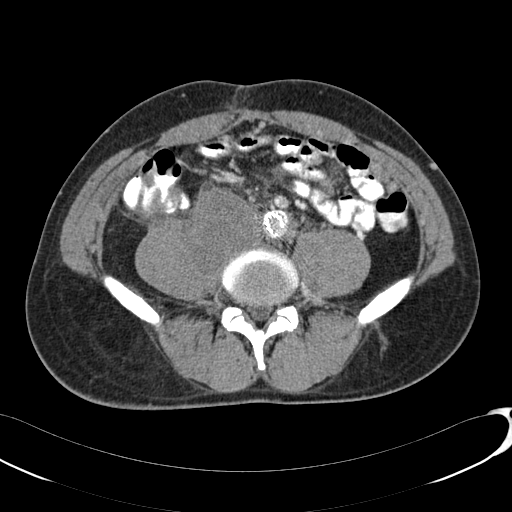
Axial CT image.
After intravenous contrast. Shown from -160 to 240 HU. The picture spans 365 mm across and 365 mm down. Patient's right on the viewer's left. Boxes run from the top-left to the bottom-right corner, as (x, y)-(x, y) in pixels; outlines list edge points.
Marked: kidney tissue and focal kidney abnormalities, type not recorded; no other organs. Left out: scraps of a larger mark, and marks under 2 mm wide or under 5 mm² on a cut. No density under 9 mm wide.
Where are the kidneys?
The slice lies below the level of the kidneys, by roughly 4 cm; no kidney tissue is cut.
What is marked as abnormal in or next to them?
None.